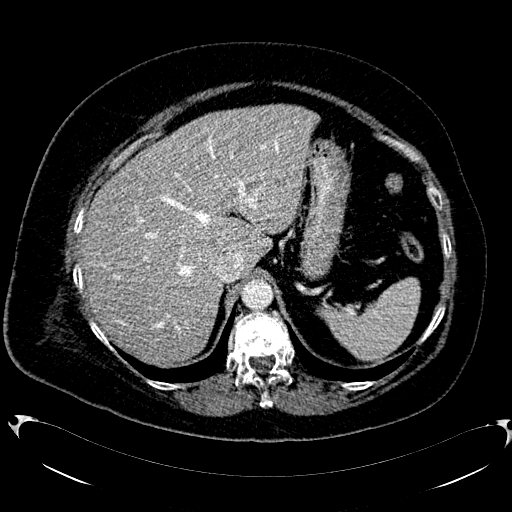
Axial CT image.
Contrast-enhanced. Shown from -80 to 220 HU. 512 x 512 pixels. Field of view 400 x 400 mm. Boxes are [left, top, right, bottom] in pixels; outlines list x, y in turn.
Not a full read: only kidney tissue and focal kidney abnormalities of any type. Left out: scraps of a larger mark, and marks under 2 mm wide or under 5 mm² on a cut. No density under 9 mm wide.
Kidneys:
The slice lies above the level of the kidneys, by roughly 3 cm; no kidney tissue is cut.